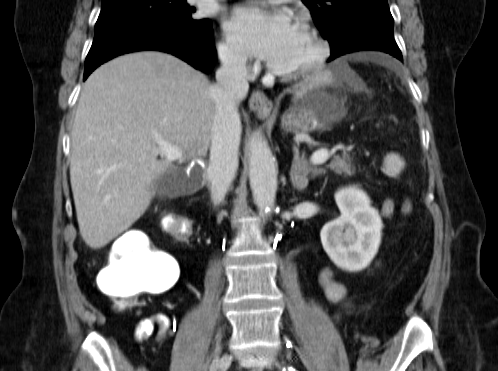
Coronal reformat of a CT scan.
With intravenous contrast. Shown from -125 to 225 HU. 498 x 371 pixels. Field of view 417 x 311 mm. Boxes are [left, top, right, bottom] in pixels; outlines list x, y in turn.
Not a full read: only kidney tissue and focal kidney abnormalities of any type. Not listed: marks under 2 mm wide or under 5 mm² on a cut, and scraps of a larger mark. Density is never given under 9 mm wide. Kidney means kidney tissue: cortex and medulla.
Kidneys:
No right kidney on this image. Left kidney tissue: outline [345, 186, 357, 186, 366, 192, 369, 196, 371, 204, 379, 212, 383, 224, 382, 238, 379, 250, 374, 259, 371, 261, 371, 263, 360, 272, 348, 272, 339, 268, 333, 263, 327, 255, 320, 240, 320, 231, 323, 228, 324, 224, 329, 220, 332, 220, 337, 217, 340, 213, 334, 196, 339, 188].
No lesion is recorded in the left kidney on this cut.